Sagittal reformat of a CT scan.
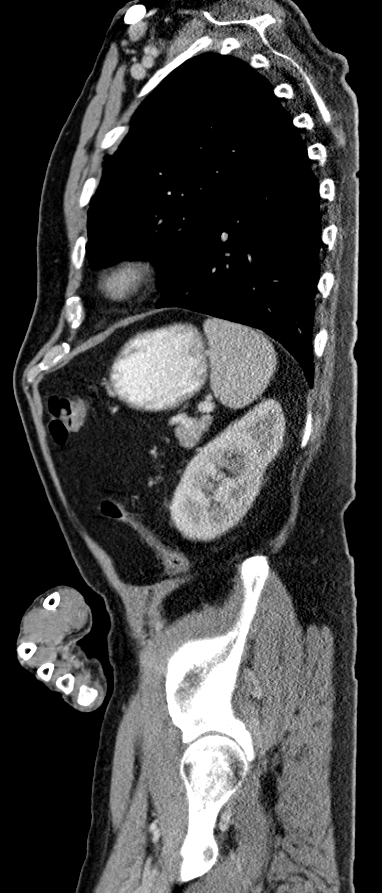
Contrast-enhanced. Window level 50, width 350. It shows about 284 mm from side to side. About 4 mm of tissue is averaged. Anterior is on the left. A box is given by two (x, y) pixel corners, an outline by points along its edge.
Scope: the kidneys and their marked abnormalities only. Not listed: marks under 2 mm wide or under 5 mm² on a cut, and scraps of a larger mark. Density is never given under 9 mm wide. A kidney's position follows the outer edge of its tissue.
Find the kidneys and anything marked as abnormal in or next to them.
Left kidney (168, 398)-(288, 543).
The left kidney shows no marked lesion here.